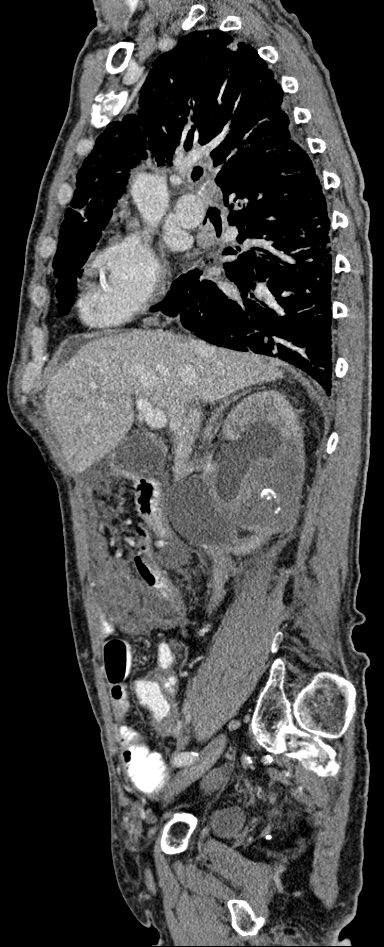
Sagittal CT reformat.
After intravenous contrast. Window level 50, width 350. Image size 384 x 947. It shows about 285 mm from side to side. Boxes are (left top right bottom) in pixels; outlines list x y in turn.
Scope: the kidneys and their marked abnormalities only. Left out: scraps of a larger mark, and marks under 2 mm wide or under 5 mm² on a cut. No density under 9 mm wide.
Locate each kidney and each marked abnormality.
Right kidney tissue: in two parts, outline (265 390 274 390 284 396 288 400 286 405 300 418 304 434 304 453 286 450 278 455 269 457 265 461 259 461 260 458 264 457 269 453 272 449 282 447 284 445 281 438 273 430 268 427 261 425 244 432 239 439 229 440 223 438 226 429 227 418 232 413 235 407 248 397) and outline (244 526 250 528 263 528 264 529 279 528 281 530 271 535 266 540 264 544 251 553 244 555 238 555 233 553 232 548 238 541 240 541 244 537 248 536 251 533 251 532 249 530 243 528).
Abnormality of the right kidney, 74 mm, outline (285 450 292 450 306 454 305 465 299 475 299 476 302 478 302 482 299 490 299 512 295 520 296 523 283 529 249 528 233 523 229 509 221 503 231 500 238 493 239 482 243 478 242 476 248 465 255 461 264 461 268 457 276 455); average density 35 HU, close to the kidney tissue beside it (about 35 HU), partly over 300 HU.